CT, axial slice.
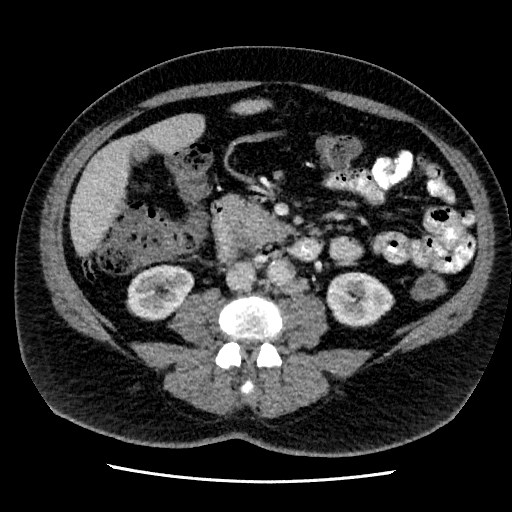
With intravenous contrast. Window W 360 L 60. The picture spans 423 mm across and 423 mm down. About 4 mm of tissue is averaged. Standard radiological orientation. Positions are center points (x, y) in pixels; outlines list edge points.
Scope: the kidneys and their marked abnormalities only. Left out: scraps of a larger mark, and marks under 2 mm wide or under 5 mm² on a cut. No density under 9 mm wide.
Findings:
Right kidney tissue: outline (164, 265) (184, 268) (192, 274) (194, 285) (192, 286) (189, 294) (185, 297) (181, 305) (178, 308) (176, 308) (175, 311) (170, 313) (167, 317) (155, 320) (141, 318) (133, 313) (128, 306) (128, 289) (131, 286) (133, 279) (136, 278) (140, 273) (151, 268) (160, 267); the slice crosses its lower third. Left kidney tissue: outline (347, 273) (366, 273) (364, 274) (374, 277) (383, 286) (389, 289) (393, 299) (395, 300) (391, 309) (385, 315) (383, 315) (378, 321) (373, 324) (370, 324) (369, 326) (352, 327) (348, 324) (340, 322) (335, 317) (333, 311) (330, 309) (328, 303) (328, 290) (330, 284) (336, 277), cut through its lower third.
No focal abnormality is recorded in either kidney on this cut.